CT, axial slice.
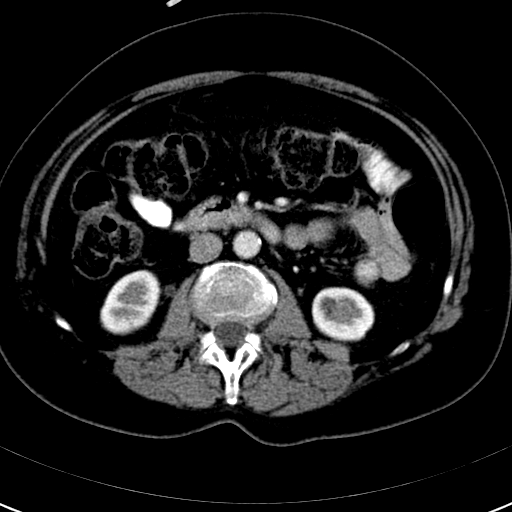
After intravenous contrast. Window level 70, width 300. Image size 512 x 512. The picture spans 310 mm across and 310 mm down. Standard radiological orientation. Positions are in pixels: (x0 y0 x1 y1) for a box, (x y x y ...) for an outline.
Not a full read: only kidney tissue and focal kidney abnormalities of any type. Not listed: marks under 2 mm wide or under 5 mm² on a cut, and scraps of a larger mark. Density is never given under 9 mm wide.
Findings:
Right kidney tissue: outline (140 270 145 270 149 274 152 274 157 279 158 284 157 299 150 317 142 326 138 328 129 329 126 332 112 332 109 330 102 319 103 308 110 292 124 278 123 277 133 273 134 271), cut through its lower pole. Left kidney tissue: outline (326 288 348 288 351 290 358 291 371 304 374 311 374 322 372 326 365 331 365 334 361 339 339 339 327 335 318 329 314 323 312 309 314 301 319 293), cut through its lower pole.
No focal abnormality is marked in either kidney on this image.